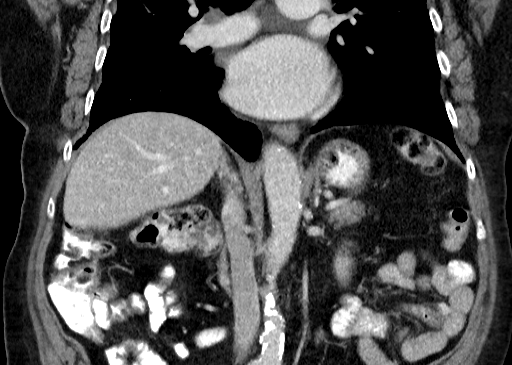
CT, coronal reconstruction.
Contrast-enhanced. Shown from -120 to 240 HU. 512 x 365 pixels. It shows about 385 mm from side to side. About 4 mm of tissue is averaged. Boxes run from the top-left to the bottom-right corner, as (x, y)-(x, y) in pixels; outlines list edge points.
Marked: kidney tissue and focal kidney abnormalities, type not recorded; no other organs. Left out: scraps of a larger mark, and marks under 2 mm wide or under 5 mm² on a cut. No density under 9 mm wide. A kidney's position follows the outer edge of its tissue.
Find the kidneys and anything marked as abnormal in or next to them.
The right kidney is not seen on this cut. The left renal parenchyma is at (332, 250)-(355, 282).
The left kidney shows no marked abnormality here.